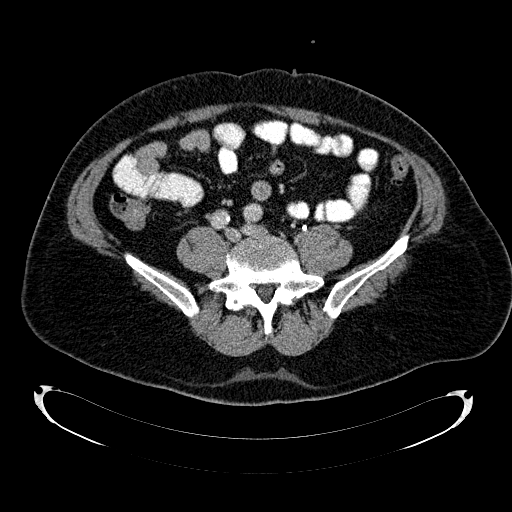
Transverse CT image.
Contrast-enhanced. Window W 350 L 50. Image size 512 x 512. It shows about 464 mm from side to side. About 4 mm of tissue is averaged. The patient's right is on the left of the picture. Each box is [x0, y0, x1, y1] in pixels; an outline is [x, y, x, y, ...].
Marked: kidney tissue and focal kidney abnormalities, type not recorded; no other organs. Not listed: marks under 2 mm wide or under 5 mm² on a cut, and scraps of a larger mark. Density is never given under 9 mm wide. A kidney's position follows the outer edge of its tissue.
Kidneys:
This slice is roughly 5 cm below the level of the kidneys and shows no kidney.